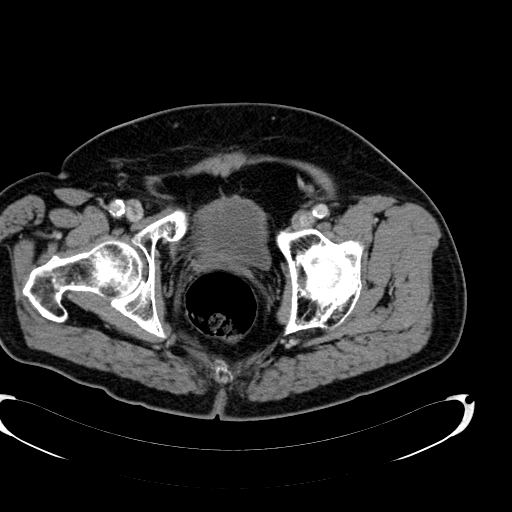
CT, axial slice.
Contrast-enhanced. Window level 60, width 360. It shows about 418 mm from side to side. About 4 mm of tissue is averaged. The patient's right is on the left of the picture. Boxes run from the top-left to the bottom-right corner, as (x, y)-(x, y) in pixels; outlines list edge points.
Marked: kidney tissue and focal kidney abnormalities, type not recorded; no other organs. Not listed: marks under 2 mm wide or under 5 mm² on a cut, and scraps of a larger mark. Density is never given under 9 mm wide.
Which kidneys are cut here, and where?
No kidney is on this slice, which lies about 15 cm below the level of the kidneys.
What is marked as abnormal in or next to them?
None.